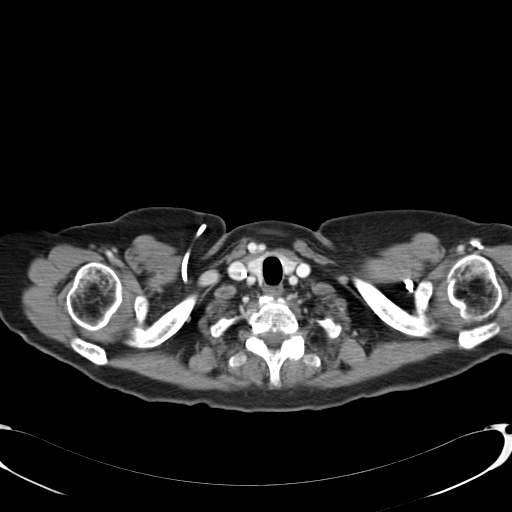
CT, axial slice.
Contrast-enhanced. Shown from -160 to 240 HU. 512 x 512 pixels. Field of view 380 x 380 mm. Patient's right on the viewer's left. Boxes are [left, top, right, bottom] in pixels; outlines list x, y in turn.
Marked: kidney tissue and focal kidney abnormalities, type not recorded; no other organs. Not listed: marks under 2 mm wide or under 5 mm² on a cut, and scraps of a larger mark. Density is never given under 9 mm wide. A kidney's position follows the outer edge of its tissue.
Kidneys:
This slice is about 26 cm above the level of the kidneys and shows no kidney.